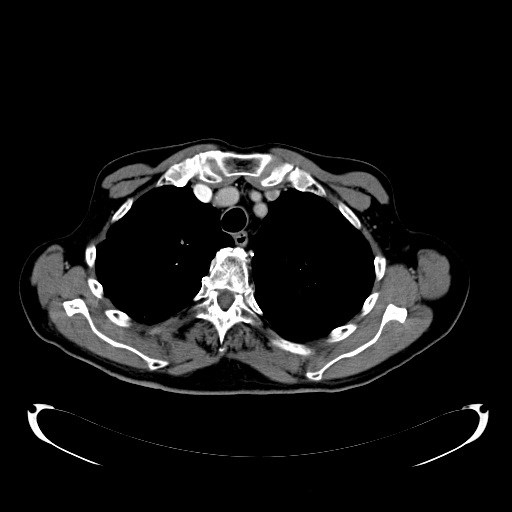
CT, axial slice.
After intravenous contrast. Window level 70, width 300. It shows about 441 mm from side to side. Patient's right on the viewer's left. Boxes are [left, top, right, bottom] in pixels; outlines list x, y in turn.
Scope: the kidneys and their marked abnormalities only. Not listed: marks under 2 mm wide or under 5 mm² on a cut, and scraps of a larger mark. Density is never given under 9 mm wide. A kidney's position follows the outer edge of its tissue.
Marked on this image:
This slice is about 21 cm above the level of the kidneys and shows no kidney.